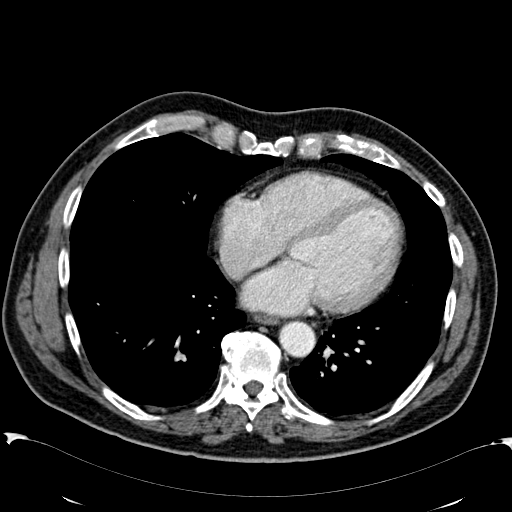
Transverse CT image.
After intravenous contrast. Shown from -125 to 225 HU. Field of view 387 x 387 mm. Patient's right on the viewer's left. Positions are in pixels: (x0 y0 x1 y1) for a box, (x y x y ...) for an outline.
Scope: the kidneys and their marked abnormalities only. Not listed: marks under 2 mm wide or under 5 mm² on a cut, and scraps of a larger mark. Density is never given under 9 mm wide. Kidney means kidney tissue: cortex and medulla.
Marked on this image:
The slice lies above the level of the kidneys, by about 7 cm; no kidney tissue is cut.